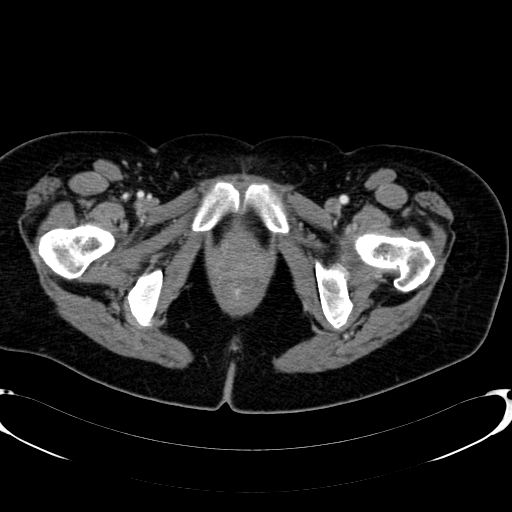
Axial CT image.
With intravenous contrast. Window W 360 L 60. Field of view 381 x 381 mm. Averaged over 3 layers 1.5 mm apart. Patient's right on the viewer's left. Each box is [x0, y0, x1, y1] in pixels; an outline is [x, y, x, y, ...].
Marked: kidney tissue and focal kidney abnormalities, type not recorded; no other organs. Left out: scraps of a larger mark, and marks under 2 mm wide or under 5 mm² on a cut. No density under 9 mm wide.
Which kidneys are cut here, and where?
The slice lies below the level of the kidneys, by roughly 19 cm; no kidney tissue is cut.
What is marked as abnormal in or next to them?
None.